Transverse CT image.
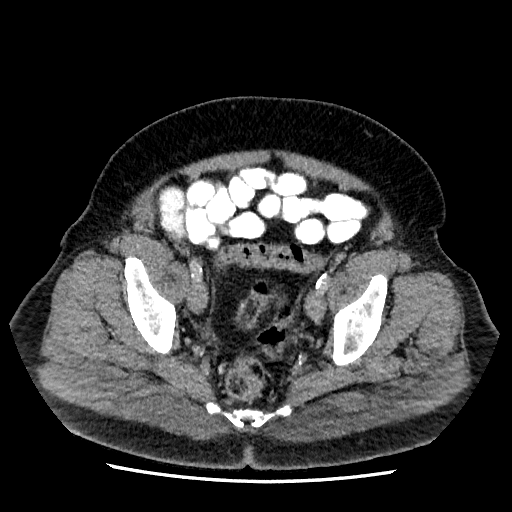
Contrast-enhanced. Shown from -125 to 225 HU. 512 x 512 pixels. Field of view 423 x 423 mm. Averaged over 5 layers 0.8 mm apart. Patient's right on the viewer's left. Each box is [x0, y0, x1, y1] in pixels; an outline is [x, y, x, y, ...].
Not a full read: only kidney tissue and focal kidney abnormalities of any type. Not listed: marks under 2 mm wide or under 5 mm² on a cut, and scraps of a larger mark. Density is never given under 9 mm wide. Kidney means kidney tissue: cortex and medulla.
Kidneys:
This slice is about 10 cm below the level of the kidneys and shows no kidney.